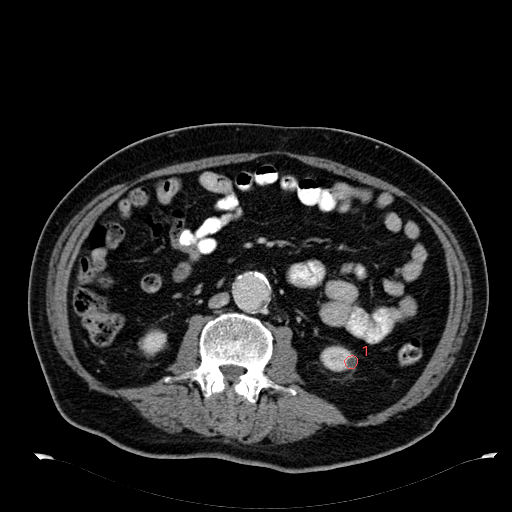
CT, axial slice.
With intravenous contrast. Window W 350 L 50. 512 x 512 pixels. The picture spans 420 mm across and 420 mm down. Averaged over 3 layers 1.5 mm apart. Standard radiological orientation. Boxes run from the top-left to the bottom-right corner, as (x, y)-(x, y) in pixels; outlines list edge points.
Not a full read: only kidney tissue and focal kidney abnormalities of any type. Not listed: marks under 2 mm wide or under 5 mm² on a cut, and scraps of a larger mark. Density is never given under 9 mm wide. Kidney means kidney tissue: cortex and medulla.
Right kidney tissue: outline (154, 329) (160, 329) (164, 333) (166, 333) (166, 344) (160, 351) (156, 352) (154, 355) (149, 355) (146, 354) (141, 349) (140, 341) (150, 330), at the level of its lower pole. Left kidney tissue: outline (335, 345) (343, 346) (346, 349) (351, 351) (352, 354) (354, 354) (354, 357) (349, 358) (346, 361) (347, 365) (349, 367) (346, 371) (343, 372) (330, 371) (329, 369) (324, 366) (322, 362) (321, 355) (323, 350) (326, 349) (328, 346) (334, 346), at the level of its lower pole.
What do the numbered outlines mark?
1. The left kidney has an abnormality of 9 mm, lateral part.